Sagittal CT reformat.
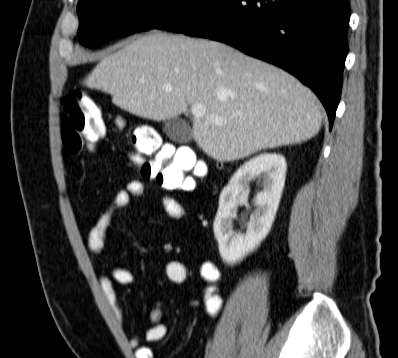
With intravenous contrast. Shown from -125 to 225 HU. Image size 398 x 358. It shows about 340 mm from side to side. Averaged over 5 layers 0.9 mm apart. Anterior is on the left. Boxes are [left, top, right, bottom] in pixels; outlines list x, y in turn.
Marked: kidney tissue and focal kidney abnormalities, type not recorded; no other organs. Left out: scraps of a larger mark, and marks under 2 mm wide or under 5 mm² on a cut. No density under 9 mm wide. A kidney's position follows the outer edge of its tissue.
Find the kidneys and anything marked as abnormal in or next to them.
Right kidney [211, 152, 288, 267].
The right kidney shows no marked lesion here.